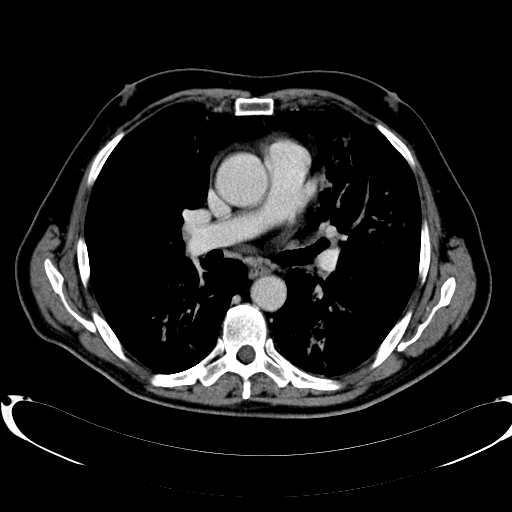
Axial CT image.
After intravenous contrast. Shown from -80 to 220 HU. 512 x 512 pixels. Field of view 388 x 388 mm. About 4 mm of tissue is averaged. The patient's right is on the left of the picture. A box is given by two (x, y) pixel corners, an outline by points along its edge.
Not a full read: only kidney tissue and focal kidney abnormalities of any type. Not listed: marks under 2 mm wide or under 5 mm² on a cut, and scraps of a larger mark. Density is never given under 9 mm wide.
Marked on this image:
No kidney is on this slice, which lies about 17 cm above the level of the kidneys.